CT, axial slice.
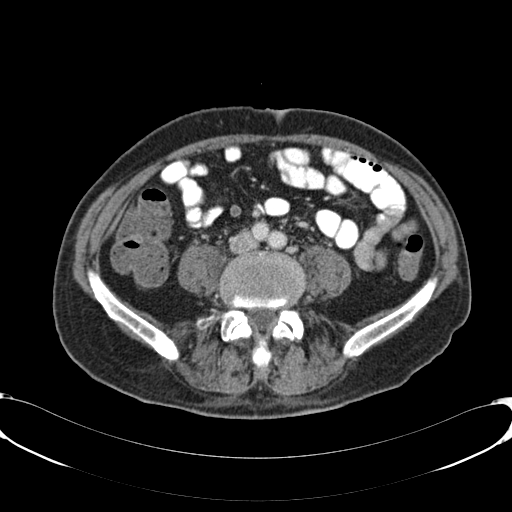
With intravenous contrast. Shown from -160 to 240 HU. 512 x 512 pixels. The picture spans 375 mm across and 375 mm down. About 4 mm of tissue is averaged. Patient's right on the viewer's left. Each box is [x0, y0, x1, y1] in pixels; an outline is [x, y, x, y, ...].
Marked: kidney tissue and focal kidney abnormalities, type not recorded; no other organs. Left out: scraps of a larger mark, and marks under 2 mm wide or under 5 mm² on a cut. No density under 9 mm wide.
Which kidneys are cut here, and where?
No kidney is on this slice, which lies about 3 cm below the level of the kidneys.
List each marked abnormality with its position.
None.